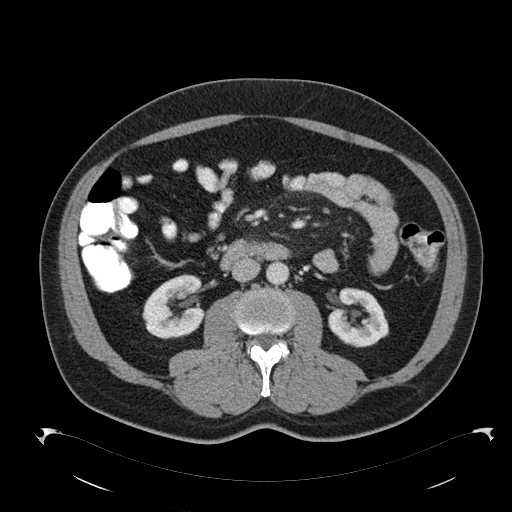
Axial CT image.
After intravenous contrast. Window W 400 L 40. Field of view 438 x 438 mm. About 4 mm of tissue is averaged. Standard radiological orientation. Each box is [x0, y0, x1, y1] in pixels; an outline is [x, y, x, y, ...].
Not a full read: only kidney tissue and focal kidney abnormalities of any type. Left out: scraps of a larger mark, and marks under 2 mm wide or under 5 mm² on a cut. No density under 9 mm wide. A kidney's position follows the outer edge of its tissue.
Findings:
Right kidney tissue: outline [183, 274, 188, 274, 188, 276, 194, 276, 198, 278, 201, 284, 193, 292, 179, 290, 167, 298, 166, 313, 170, 319, 175, 320, 180, 318, 190, 309, 199, 309, 203, 311, 201, 322, 194, 330, 188, 334, 184, 334, 178, 337, 158, 337, 149, 332, 147, 329, 147, 320, 146, 318, 144, 321, 145, 303, 151, 295, 163, 284, 173, 279, 174, 277, 183, 276], cut through its interpolar region. Left kidney tissue: outline [343, 288, 356, 288, 360, 291, 365, 291, 376, 299, 376, 302, 383, 310, 385, 320, 388, 323, 388, 334, 378, 341, 372, 343, 371, 345, 365, 346, 357, 346, 347, 343, 336, 335, 336, 333, 330, 328, 329, 316, 333, 312, 339, 310, 344, 314, 344, 318, 350, 326, 357, 328, 365, 325, 368, 326, 371, 323, 371, 320, 369, 318, 368, 313, 359, 304, 346, 304, 340, 299, 340, 291].
No focal abnormality is marked in the right kidney on this image.